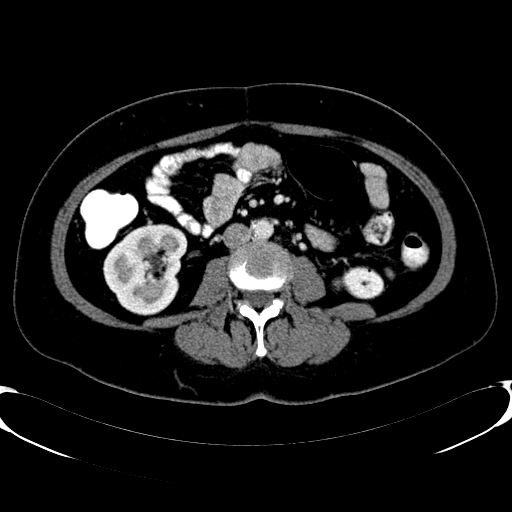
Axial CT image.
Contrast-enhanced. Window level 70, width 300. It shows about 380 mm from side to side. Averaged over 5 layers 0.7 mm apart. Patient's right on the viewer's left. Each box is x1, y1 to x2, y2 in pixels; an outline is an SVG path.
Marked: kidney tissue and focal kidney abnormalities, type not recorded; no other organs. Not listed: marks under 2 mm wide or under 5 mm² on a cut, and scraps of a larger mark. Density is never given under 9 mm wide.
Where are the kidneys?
Right kidney tissue: x1=101 y1=222 x2=190 y2=318. The left renal fossa holds no kidney.
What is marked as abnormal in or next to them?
The right kidney shows no marked abnormality here.